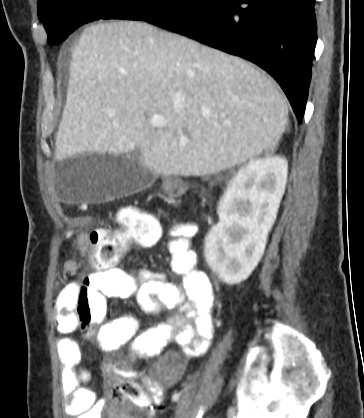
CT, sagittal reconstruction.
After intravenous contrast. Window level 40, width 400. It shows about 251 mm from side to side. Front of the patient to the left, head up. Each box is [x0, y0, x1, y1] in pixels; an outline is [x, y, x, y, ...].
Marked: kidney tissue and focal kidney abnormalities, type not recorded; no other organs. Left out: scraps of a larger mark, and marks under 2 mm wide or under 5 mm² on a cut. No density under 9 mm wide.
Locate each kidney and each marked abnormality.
Right kidney tissue: outline [274, 157, 281, 157, 287, 163, 286, 184, 284, 188, 284, 193, 280, 199, 276, 212, 275, 222, 269, 232, 263, 253, 251, 273, 245, 280, 236, 284, 220, 280, 218, 278, 218, 275, 210, 266, 205, 255, 207, 238, 219, 220, 219, 203, 232, 180, 243, 169, 253, 162].
No focal abnormality is marked in the right kidney on this image.